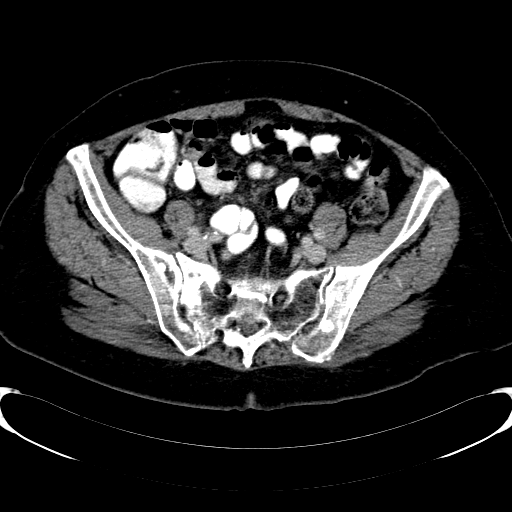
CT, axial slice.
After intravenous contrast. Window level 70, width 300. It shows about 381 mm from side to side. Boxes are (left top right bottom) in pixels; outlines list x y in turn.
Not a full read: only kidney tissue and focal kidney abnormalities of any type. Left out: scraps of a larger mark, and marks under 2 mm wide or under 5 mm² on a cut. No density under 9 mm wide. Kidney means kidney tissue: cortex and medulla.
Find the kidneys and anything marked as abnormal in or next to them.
No kidney is on this slice, which lies about 5 cm below the level of the kidneys.